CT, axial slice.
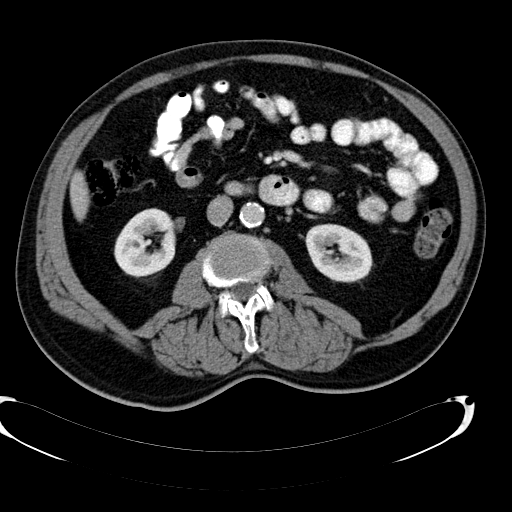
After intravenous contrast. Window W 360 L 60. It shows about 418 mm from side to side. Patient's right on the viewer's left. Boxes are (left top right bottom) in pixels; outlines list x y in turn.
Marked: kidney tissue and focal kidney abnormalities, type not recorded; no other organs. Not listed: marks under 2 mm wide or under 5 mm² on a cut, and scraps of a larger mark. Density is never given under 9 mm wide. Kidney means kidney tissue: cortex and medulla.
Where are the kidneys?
Right kidney (113 206 177 278). Left kidney tissue: (304 222 374 284).
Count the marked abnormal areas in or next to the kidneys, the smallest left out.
One.
- 6 x 6 mm focal abnormality of the right kidney, at (132 240 141 249).
No focal abnormality is recorded in the left kidney on this cut.